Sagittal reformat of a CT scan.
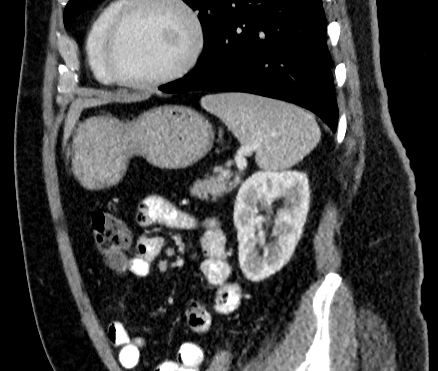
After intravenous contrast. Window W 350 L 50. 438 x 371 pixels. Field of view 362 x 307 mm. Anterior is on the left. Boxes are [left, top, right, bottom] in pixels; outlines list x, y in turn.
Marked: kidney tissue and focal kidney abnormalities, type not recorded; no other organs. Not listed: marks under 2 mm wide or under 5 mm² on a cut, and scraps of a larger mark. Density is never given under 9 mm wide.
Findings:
Left kidney [232, 168, 312, 284].